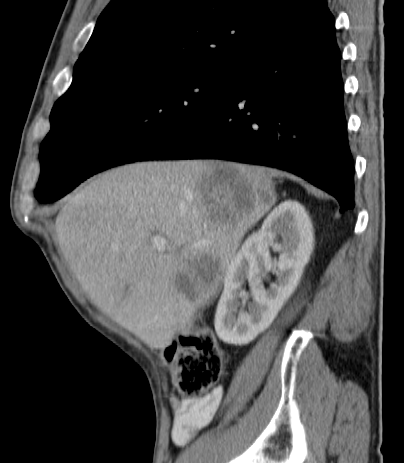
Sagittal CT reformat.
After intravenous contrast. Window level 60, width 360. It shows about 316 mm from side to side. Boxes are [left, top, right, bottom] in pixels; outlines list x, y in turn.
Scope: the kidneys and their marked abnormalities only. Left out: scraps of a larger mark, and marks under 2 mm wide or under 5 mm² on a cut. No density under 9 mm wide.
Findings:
Right kidney tissue: outline [287, 198, 293, 198, 299, 202, 308, 213, 313, 228, 314, 244, 312, 254, 309, 258, 309, 261, 304, 269, 303, 275, 293, 295, 289, 298, 278, 313, 272, 324, 261, 334, 254, 338, 252, 342, 245, 346, 228, 345, 221, 341, 214, 330, 214, 317, 217, 310, 217, 305, 220, 301, 225, 288, 225, 274, 227, 266, 244, 242, 261, 228, 263, 221, 274, 209].
No abnormality is recorded in the right kidney on this cut.